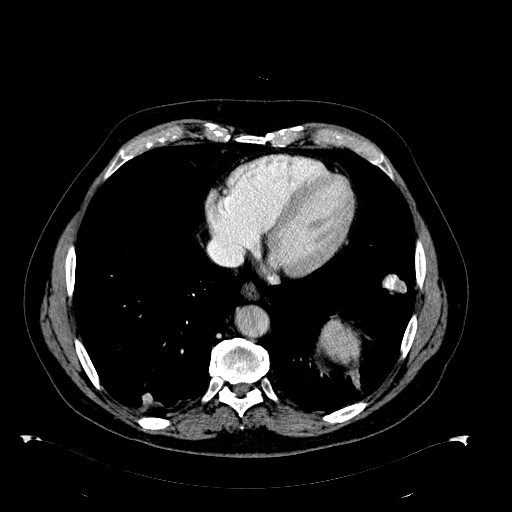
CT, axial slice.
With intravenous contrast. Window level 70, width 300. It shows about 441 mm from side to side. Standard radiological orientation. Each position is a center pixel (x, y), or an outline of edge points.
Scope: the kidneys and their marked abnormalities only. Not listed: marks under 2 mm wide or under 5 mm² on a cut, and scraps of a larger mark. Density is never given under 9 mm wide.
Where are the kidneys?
This slice is about 5 cm above the level of the kidneys and shows no kidney.
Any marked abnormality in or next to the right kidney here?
No.
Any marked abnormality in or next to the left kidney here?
No.